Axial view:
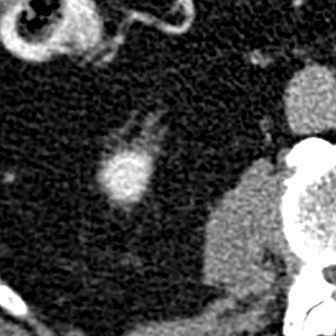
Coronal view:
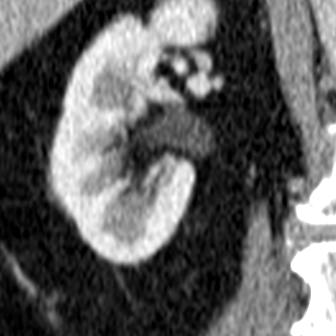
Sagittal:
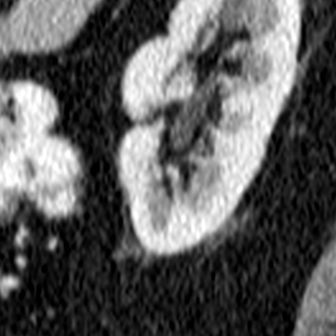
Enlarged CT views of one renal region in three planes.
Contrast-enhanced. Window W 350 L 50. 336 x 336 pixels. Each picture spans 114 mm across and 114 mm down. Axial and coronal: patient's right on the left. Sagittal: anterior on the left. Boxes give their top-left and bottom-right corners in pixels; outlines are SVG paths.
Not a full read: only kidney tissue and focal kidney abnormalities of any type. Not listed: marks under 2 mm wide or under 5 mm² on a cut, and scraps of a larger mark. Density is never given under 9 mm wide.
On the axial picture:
The right renal parenchyma is at x1=98 y1=140 x2=157 y2=207, at the level of its lower pole.
No focal abnormality is marked in the right kidney on this image.
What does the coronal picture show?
The right renal parenchyma is at x1=47 y1=0 x2=216 y2=270.
No focal lesion is recorded in the right kidney on this cut.
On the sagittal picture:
Right kidney tissue: x1=117 y1=0 x2=304 y2=262 (cut off by the picture's edge).
No focal abnormality is marked in the right kidney on this image.